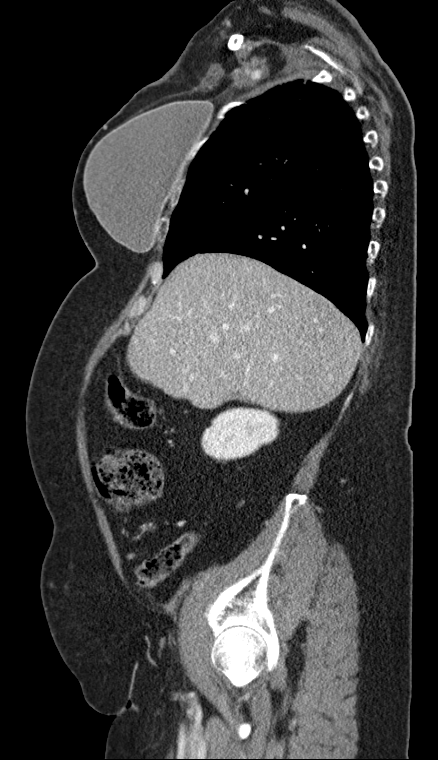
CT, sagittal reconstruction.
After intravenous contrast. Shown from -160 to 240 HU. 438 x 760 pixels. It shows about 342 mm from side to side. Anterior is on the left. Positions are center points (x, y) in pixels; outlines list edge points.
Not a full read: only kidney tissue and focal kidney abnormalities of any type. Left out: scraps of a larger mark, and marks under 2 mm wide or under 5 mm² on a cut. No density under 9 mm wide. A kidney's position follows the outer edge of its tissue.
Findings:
Right kidney tissue: outline (238, 408) (258, 410) (269, 414) (275, 418) (278, 423) (277, 435) (271, 441) (260, 446) (255, 451) (239, 457) (229, 460) (218, 460) (211, 457) (205, 452) (202, 446) (202, 439) (206, 429) (220, 415) (230, 410).
No focal abnormality is recorded in the right kidney on this cut.